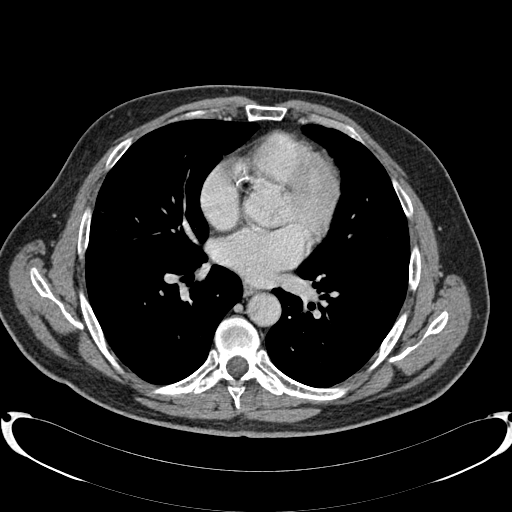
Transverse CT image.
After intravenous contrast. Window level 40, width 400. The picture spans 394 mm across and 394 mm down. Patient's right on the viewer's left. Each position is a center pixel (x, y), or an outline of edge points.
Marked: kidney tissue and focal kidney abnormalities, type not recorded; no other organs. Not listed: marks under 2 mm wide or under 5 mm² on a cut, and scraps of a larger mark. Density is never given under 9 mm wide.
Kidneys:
No kidney is on this slice, which lies roughly 12 cm above the level of the kidneys.